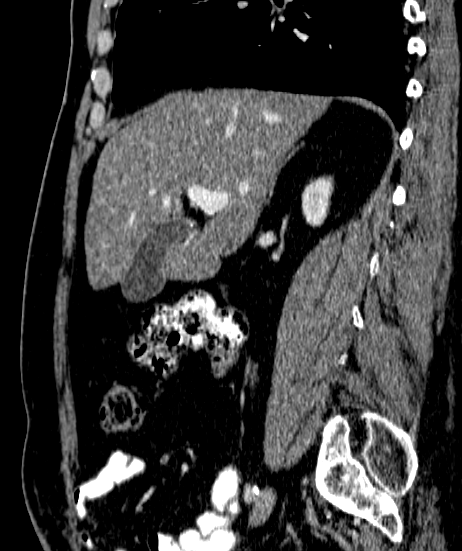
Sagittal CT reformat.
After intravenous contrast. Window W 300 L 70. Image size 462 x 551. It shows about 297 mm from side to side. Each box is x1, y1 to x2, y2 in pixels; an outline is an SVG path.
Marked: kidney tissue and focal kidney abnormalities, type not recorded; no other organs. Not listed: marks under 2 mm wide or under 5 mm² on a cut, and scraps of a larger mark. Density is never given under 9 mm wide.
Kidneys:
Right kidney x1=300 y1=178 x2=333 y2=228.
No focal abnormality is marked in the right kidney on this image.